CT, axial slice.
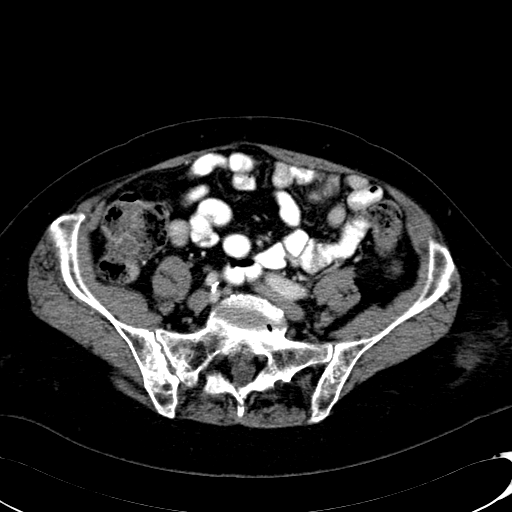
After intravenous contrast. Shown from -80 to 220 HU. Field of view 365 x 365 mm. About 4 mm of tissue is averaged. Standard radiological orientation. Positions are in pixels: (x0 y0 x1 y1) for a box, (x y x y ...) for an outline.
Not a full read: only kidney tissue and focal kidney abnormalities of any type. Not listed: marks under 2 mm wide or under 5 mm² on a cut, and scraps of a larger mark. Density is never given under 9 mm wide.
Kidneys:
This slice is about 4 cm below the level of the kidneys and shows no kidney.